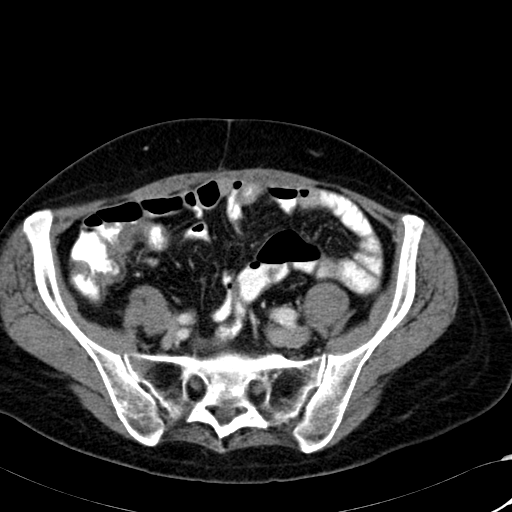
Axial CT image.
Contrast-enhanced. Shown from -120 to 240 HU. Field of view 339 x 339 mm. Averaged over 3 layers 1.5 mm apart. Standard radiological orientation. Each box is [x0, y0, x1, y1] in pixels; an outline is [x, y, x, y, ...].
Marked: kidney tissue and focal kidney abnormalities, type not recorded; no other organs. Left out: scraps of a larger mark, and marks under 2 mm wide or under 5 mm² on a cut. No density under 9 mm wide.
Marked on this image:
No kidney is on this slice, which lies roughly 8 cm below the level of the kidney.